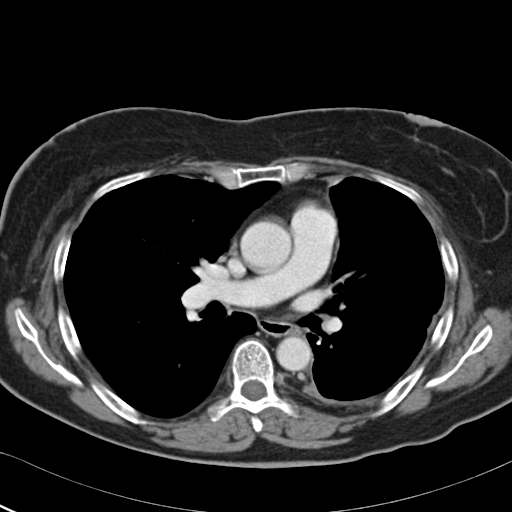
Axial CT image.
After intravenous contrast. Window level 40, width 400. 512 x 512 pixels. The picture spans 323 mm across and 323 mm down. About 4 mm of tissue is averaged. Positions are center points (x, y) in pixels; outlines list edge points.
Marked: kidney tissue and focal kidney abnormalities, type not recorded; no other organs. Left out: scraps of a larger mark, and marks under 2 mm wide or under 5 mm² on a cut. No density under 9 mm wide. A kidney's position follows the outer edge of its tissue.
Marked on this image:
The slice lies above the level of the kidneys, by roughly 14 cm; no kidney tissue is cut.